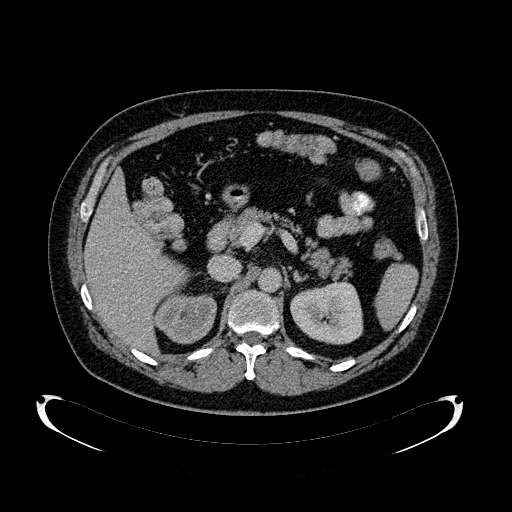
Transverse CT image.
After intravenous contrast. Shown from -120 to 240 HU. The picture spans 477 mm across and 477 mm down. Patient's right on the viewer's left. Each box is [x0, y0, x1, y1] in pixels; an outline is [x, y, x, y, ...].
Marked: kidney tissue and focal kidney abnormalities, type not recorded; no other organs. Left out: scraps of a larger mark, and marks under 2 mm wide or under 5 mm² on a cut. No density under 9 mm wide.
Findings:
Right kidney [154, 294, 219, 346], at the level of its upper third. The left renal parenchyma is at [289, 281, 364, 346], at the level of its upper third.
No focal abnormality is marked in either kidney on this image.